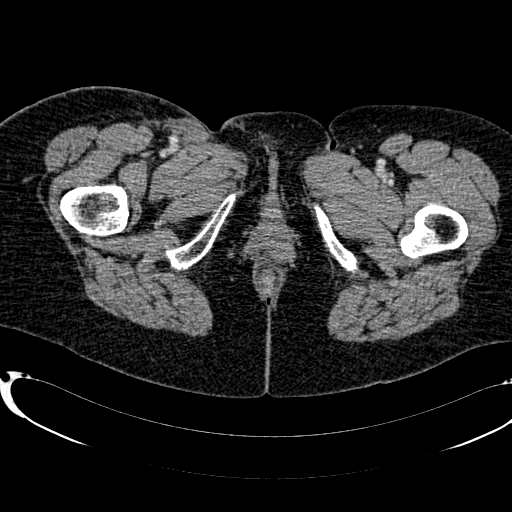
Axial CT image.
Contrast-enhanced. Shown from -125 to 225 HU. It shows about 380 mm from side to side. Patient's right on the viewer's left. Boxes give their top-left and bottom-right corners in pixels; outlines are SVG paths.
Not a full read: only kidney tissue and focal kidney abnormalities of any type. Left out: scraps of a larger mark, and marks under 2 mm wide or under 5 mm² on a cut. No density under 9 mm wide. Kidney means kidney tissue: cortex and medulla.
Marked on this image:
The slice lies below the level of the kidneys, by roughly 20 cm; no kidney tissue is cut.